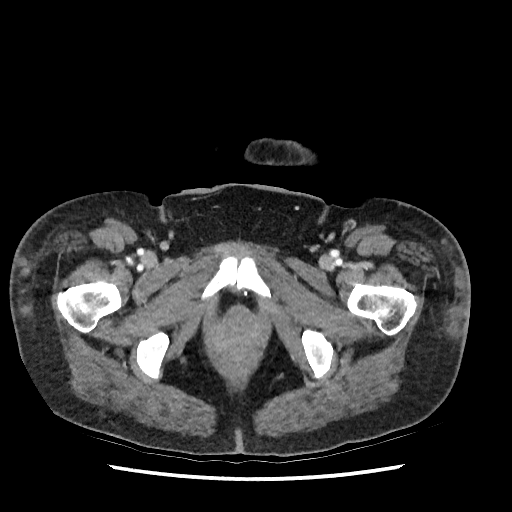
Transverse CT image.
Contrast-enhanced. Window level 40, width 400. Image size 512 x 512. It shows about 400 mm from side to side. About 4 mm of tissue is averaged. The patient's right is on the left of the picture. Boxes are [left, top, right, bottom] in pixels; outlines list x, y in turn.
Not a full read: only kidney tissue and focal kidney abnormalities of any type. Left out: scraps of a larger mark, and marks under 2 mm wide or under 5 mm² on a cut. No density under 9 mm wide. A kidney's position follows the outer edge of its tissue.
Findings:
No kidney is on this slice, which lies about 17 cm below the level of the kidneys.